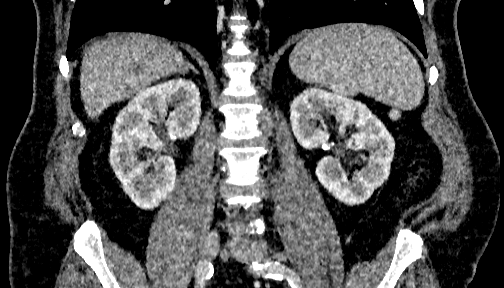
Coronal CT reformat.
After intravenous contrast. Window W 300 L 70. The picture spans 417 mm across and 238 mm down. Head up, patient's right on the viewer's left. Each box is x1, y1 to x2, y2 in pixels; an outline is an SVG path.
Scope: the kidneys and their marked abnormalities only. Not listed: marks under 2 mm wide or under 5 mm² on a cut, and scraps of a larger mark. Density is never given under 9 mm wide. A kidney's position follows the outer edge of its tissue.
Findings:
Right kidney x1=108 y1=77 x2=203 y2=212. Left kidney tissue: x1=288 y1=86 x2=397 y2=208.
No focal abnormality is marked in either kidney on this image.